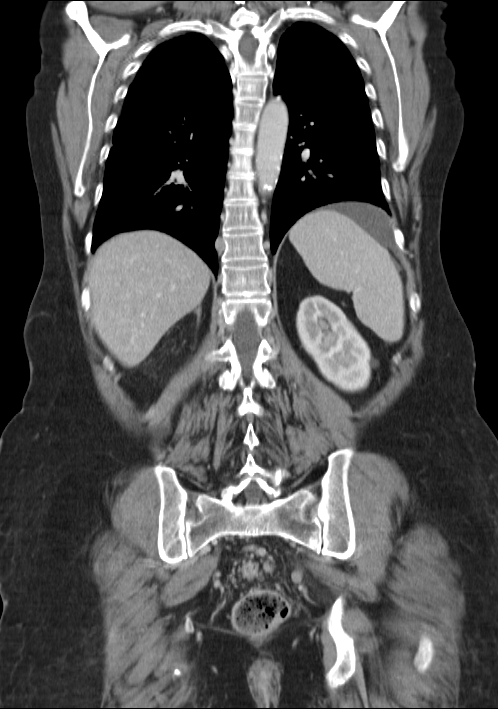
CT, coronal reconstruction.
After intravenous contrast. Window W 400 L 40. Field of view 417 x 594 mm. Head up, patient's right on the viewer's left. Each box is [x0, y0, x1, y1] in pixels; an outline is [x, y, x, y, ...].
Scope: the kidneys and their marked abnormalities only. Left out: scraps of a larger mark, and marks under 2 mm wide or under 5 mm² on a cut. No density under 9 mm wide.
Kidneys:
The right kidney is not seen on this cut. Left kidney [294, 293, 374, 394].
- 0.9 x 0.8 cm focal lesion of the left kidney, lateral part, at [368, 358, 380, 369].